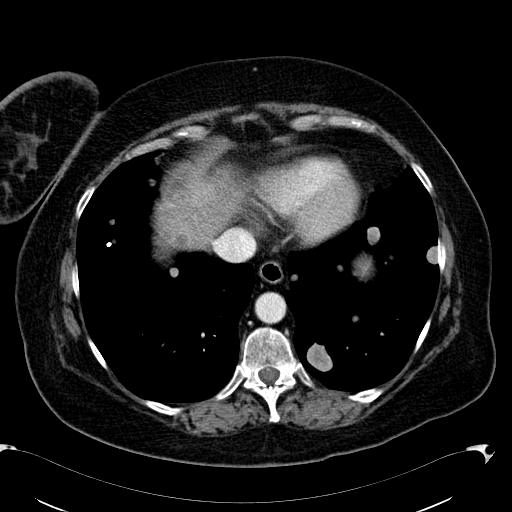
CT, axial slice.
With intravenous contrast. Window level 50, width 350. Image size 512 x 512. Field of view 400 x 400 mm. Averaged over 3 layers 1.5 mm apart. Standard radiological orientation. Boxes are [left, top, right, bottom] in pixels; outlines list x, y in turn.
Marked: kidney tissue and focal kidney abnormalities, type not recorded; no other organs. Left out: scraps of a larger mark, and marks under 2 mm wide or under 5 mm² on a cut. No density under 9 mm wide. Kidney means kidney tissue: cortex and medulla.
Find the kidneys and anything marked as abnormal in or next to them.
No kidney is on this slice, which lies about 4 cm above the level of the kidneys.